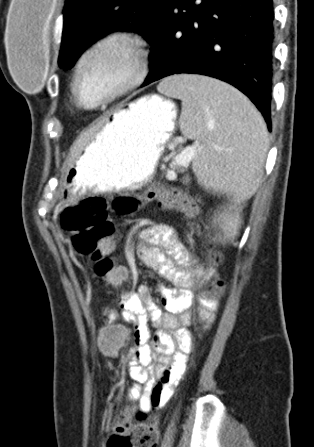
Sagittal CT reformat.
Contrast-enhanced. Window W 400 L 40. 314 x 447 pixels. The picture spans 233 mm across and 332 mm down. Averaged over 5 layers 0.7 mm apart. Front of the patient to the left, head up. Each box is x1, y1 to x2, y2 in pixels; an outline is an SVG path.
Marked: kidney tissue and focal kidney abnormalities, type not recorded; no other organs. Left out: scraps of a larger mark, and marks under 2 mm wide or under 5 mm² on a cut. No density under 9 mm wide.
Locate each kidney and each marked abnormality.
Left kidney x1=212 y1=202 x2=243 y2=244.
No focal abnormality is marked in the left kidney on this image.